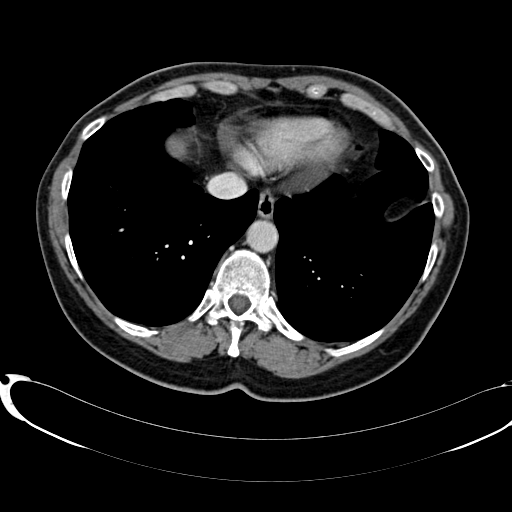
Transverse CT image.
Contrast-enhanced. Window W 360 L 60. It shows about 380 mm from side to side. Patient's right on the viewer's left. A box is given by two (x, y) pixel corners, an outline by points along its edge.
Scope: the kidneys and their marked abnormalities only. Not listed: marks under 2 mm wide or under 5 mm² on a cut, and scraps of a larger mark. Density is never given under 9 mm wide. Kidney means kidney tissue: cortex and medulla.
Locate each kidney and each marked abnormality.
The slice lies above the level of the kidneys, by about 7 cm; no kidney tissue is cut.